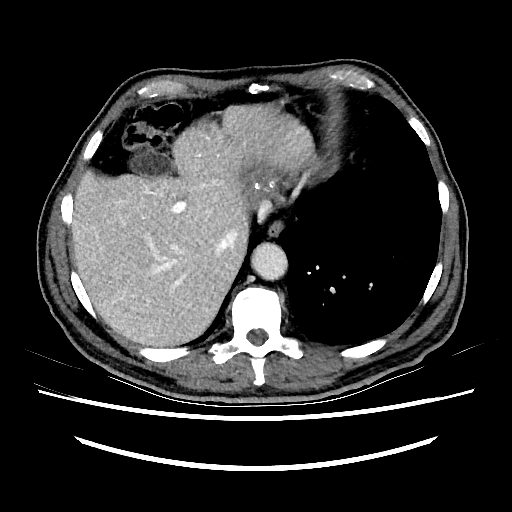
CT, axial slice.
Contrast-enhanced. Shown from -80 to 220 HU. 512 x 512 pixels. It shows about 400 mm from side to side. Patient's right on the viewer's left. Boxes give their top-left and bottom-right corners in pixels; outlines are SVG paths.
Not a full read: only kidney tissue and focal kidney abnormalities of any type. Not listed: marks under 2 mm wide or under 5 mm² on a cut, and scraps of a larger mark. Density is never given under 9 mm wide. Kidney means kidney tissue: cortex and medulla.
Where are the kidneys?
The slice lies above the level of the kidneys, by roughly 4 cm; no kidney tissue is cut.
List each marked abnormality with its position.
None.